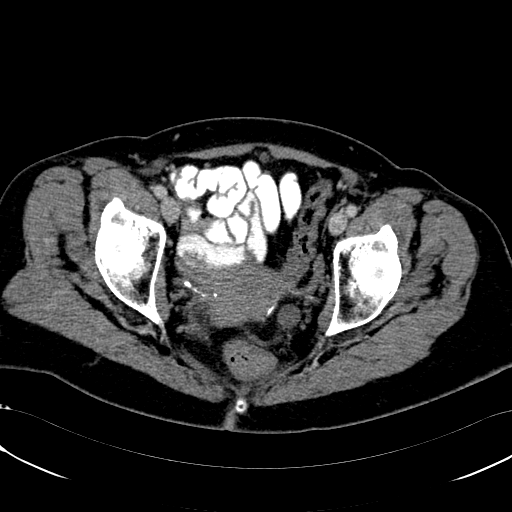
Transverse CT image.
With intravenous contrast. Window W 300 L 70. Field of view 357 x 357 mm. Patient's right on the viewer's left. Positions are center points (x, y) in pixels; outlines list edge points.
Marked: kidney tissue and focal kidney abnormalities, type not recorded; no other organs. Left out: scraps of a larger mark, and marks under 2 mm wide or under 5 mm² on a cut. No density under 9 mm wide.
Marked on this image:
No kidney is on this slice, which lies about 11 cm below the level of the kidneys.